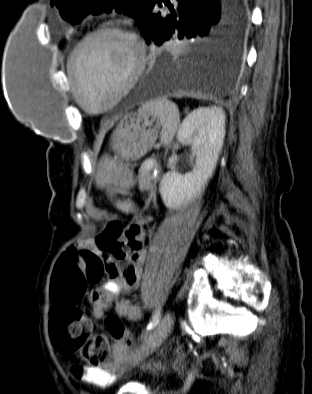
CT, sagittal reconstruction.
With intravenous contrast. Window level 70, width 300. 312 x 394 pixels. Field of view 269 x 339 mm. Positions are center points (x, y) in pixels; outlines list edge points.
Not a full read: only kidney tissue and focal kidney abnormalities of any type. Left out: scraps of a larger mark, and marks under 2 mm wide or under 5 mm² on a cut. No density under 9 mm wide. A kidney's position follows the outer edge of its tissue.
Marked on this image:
Left kidney tissue: outline (210, 106) (223, 107) (227, 116) (224, 146) (220, 153) (220, 157) (215, 170) (211, 178) (196, 199) (183, 206) (167, 207) (159, 193) (163, 175) (167, 171) (178, 171) (181, 174) (183, 174) (187, 171) (192, 170) (193, 162) (196, 157) (191, 144) (182, 143) (178, 139) (177, 133) (179, 125) (185, 117) (194, 109) (199, 107) (208, 108).
[{"finding": "lesion", "kidney": "left", "site": "upper pole", "location": "center (206, 106)"}]